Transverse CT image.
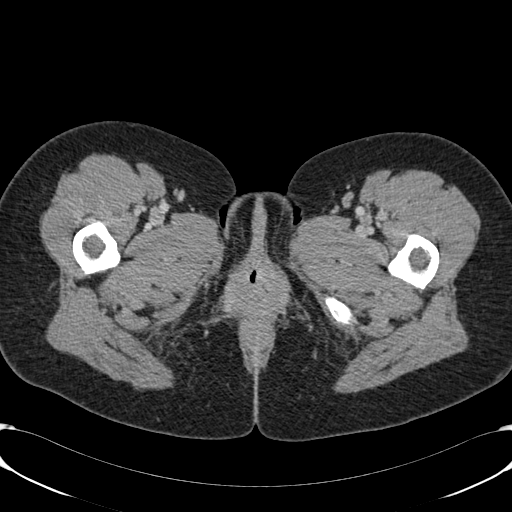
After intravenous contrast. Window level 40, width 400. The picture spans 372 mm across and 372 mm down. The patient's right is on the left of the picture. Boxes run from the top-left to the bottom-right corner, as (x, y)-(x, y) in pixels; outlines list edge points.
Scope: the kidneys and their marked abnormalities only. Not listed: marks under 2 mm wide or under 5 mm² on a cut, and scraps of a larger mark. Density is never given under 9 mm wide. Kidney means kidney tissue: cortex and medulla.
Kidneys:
No kidney is on this slice, which lies roughly 22 cm below the level of the kidneys.